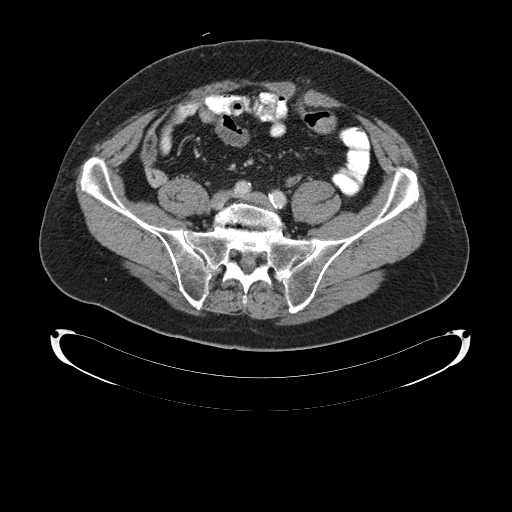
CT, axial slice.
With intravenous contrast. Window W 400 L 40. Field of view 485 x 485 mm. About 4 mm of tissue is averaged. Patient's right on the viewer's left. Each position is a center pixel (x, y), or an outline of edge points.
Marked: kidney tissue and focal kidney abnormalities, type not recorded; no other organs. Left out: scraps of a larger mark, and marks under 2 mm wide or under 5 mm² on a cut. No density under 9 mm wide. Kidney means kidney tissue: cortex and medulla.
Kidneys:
The slice lies below the level of the kidneys, by roughly 6 cm; no kidney tissue is cut.